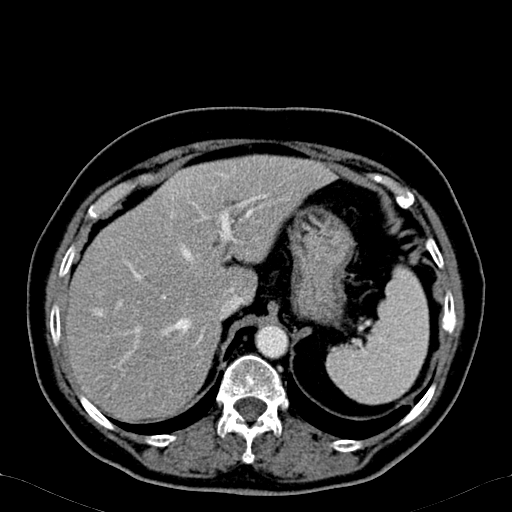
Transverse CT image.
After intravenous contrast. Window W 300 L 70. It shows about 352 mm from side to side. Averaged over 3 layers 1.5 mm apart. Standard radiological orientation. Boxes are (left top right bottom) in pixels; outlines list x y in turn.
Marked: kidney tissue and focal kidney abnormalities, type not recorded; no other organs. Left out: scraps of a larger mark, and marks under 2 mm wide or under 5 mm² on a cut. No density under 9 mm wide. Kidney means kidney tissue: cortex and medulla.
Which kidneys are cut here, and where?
The slice lies above the level of the kidney, by about 3 cm; no kidney tissue is cut.
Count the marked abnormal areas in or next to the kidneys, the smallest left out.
None.